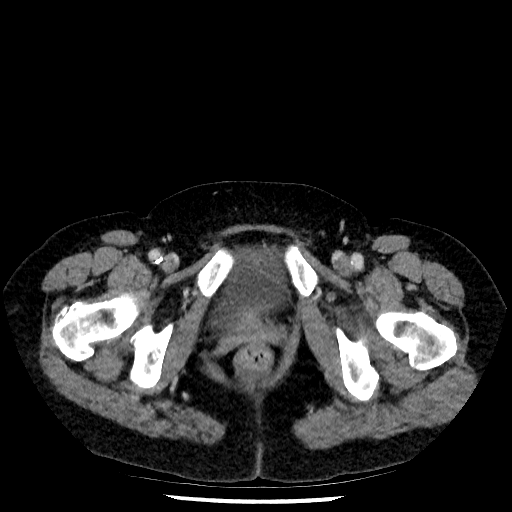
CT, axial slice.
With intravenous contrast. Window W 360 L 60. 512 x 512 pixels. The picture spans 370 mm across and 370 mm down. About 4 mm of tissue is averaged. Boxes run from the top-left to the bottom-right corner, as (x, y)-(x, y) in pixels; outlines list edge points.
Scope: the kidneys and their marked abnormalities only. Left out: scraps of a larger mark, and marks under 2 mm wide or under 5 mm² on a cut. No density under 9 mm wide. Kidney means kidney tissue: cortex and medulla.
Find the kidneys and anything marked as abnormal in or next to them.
This slice is roughly 16 cm below the level of the kidneys and shows no kidney.